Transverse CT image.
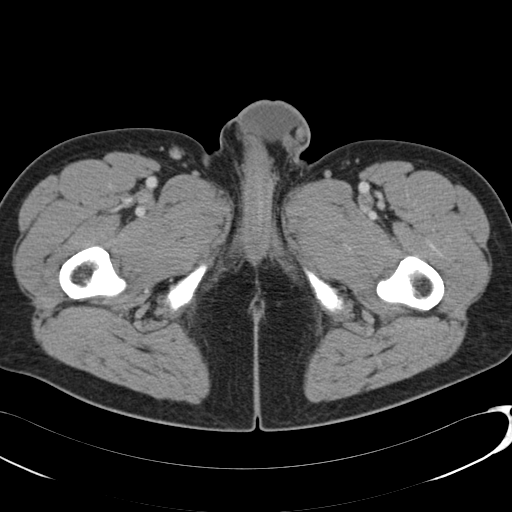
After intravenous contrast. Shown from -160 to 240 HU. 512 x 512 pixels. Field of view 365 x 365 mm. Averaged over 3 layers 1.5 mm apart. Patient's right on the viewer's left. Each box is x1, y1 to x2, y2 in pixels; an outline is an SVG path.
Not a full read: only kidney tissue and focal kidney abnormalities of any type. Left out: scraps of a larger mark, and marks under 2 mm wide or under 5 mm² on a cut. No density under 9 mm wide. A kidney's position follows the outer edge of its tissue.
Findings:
No kidney is on this slice, which lies roughly 27 cm below the level of the kidneys.